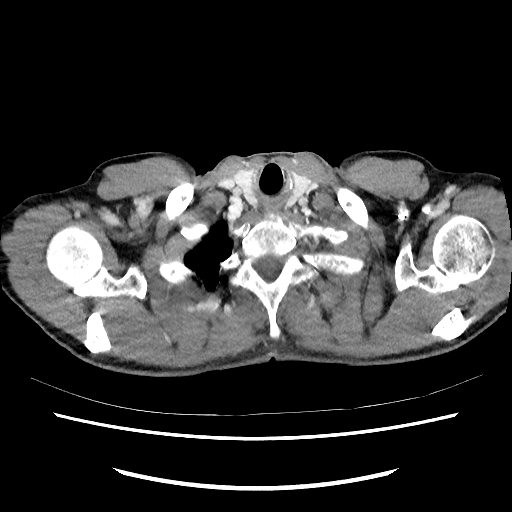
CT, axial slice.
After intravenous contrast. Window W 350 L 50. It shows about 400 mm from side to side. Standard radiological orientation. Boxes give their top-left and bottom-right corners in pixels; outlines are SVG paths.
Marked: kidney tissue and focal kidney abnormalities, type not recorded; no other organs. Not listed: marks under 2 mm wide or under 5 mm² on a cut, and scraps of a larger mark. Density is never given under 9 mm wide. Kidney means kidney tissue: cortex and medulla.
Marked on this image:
No kidney is on this slice, which lies about 27 cm above the level of the kidneys.